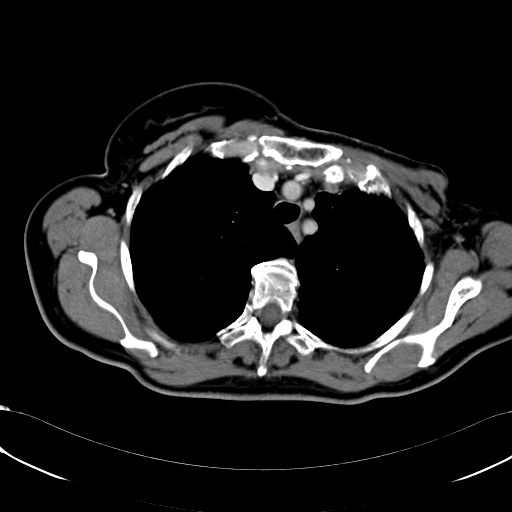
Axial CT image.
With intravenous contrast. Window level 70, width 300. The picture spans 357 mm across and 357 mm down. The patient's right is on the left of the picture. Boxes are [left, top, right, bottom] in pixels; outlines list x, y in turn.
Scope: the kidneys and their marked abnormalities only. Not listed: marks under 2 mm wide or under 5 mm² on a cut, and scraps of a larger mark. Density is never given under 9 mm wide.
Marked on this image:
The slice lies above the level of the kidneys, by roughly 23 cm; no kidney tissue is cut.